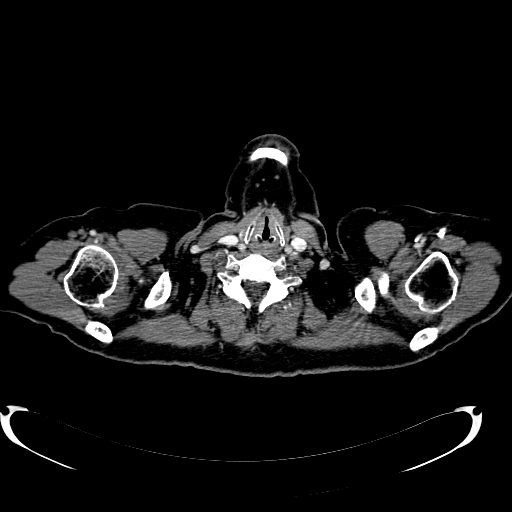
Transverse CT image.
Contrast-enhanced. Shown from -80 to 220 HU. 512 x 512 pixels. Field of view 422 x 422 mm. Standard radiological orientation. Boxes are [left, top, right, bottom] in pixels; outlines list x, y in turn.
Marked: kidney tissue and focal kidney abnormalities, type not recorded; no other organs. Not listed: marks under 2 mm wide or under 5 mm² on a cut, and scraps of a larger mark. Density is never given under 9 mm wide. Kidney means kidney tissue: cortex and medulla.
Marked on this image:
This slice is roughly 24 cm above the level of the kidneys and shows no kidney.